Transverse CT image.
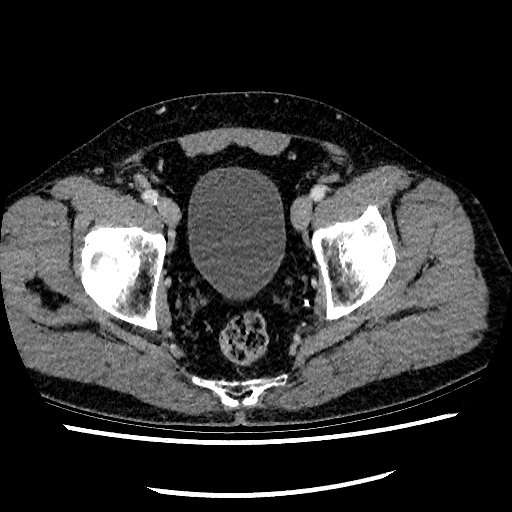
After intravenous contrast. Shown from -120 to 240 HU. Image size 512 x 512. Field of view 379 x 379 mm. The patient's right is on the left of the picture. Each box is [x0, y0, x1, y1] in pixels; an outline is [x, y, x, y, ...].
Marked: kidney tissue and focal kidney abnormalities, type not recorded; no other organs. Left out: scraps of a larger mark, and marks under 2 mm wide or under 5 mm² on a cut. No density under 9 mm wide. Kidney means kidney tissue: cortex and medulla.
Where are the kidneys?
The slice lies below the level of the kidneys, by about 16 cm; no kidney tissue is cut.
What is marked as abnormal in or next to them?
None.